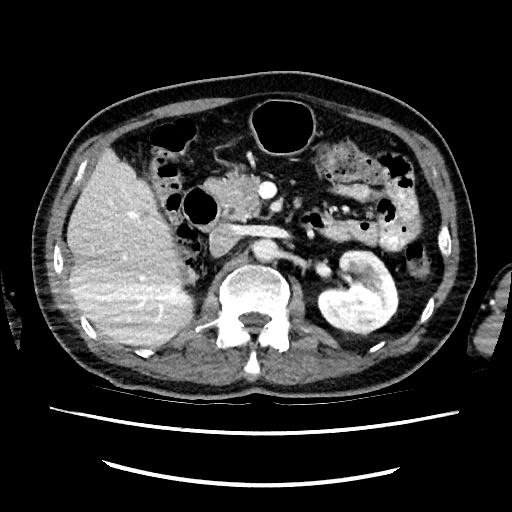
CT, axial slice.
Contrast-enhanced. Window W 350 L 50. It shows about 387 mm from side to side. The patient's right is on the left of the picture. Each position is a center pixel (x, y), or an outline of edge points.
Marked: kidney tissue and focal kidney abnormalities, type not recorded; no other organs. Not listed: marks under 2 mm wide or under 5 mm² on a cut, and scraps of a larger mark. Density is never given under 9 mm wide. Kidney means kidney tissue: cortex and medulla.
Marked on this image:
The right kidney is absent. Left kidney tissue: outline (347, 251) (366, 251) (372, 253) (379, 258) (393, 279) (396, 288) (396, 293) (398, 295) (397, 309) (392, 317) (381, 327) (365, 334) (351, 332) (335, 327) (324, 318) (318, 304) (318, 298) (321, 292) (325, 290) (348, 290) (351, 284) (353, 283) (355, 277) (352, 274) (343, 271) (340, 265) (340, 258) (342, 254) (346, 253); the slice crosses its interpolar region.
The left kidney shows no marked abnormality here.